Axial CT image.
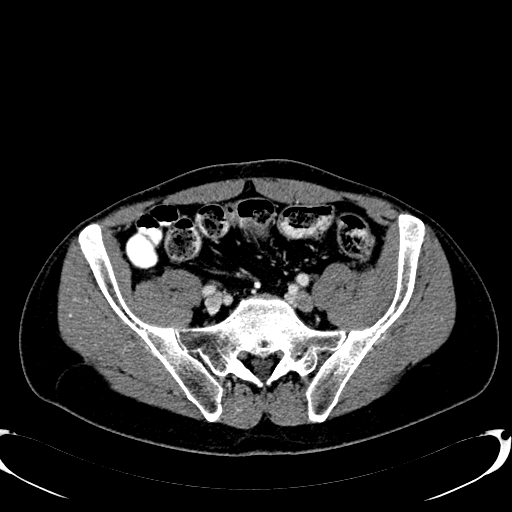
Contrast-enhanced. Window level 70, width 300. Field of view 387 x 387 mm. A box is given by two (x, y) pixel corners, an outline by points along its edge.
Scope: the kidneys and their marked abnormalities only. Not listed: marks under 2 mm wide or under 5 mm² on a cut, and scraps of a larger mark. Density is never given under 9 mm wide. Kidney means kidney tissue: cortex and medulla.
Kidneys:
No kidney is on this slice, which lies roughly 13 cm below the level of the kidney.